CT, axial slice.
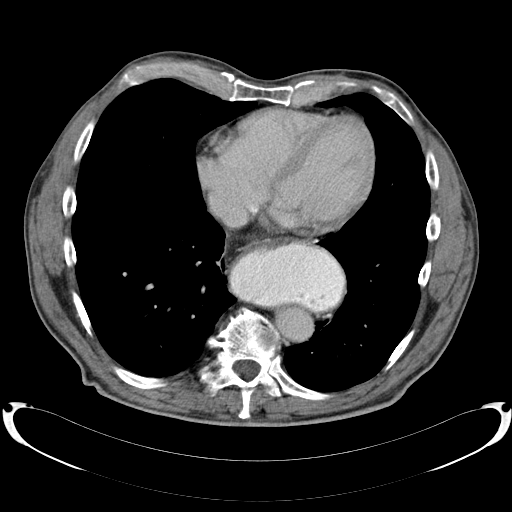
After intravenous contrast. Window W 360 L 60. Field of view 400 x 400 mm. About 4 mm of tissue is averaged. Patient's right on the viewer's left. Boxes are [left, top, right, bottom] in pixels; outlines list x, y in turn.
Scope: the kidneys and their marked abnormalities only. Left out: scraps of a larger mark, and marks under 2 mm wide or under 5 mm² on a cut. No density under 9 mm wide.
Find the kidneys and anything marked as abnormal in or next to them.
The slice lies above the level of the kidneys, by about 3 cm; no kidney tissue is cut.